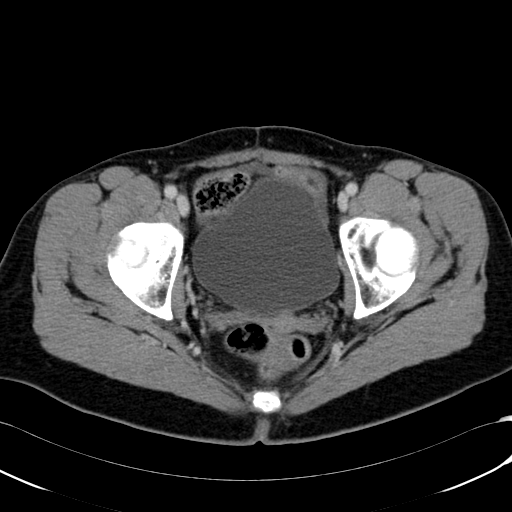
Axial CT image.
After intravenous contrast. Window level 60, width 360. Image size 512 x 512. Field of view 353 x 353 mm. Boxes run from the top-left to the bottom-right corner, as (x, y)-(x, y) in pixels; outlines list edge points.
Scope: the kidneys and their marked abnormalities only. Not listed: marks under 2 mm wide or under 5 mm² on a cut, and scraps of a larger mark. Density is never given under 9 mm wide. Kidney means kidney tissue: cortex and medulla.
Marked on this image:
The slice lies below the level of the kidneys, by roughly 15 cm; no kidney tissue is cut.